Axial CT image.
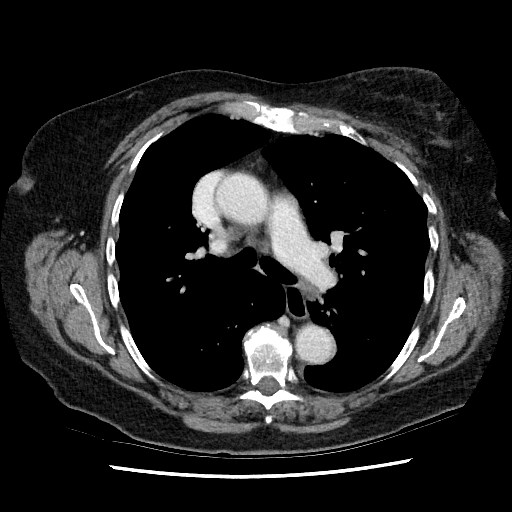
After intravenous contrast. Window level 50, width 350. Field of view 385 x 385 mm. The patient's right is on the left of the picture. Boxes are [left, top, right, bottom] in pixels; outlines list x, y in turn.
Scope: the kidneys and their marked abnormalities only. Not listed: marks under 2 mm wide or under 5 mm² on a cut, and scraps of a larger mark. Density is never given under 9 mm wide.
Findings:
The slice lies above the level of the kidneys, by about 11 cm; no kidney tissue is cut.